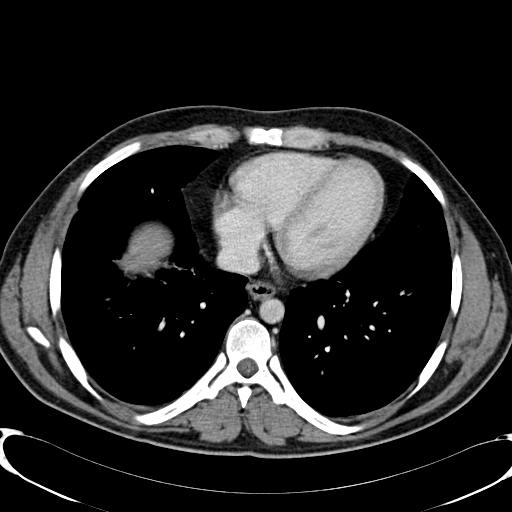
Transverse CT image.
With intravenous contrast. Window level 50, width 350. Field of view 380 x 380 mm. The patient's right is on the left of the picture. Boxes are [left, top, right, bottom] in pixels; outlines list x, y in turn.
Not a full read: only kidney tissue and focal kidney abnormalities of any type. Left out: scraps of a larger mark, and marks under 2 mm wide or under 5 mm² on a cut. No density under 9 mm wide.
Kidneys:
The slice lies above the level of the kidneys, by about 8 cm; no kidney tissue is cut.